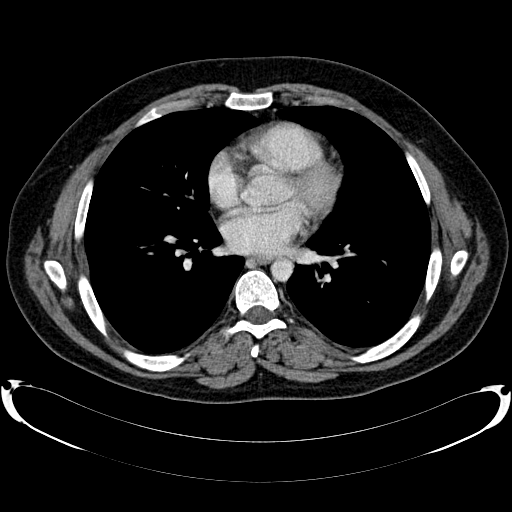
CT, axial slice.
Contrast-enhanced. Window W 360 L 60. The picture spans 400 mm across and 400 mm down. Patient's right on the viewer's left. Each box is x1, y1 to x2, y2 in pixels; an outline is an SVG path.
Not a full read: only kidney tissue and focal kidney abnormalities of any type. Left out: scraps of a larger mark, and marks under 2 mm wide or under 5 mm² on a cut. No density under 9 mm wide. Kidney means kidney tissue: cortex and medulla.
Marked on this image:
This slice is about 14 cm above the level of the kidneys and shows no kidney.